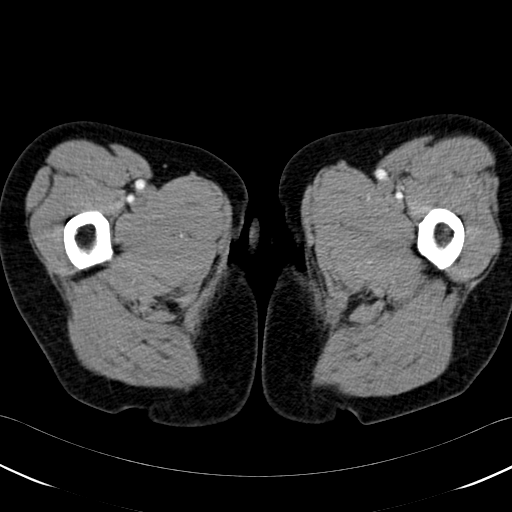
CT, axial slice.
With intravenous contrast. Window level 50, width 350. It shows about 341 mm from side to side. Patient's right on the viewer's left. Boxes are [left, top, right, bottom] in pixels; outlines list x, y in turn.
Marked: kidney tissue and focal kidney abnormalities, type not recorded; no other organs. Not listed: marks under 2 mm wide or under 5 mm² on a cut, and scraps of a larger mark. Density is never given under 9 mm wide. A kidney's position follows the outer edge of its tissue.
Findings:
This slice is about 26 cm below the level of the kidneys and shows no kidney.